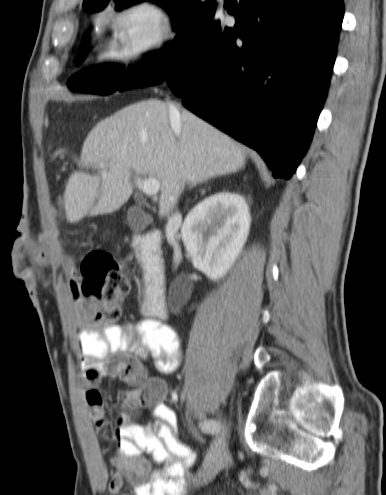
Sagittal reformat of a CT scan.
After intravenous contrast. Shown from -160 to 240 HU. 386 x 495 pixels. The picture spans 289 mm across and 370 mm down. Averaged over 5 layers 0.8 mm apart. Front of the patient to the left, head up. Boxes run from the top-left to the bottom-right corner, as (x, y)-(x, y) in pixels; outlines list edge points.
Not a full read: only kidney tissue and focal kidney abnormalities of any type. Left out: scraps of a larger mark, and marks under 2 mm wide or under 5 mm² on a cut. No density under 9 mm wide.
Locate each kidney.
Right kidney tissue: (178, 187)-(251, 283).
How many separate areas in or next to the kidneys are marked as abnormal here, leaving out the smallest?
None.
No focal abnormality is recorded in the right kidney on this cut.